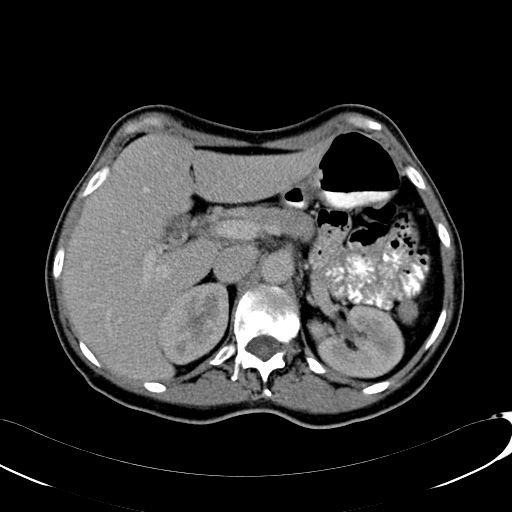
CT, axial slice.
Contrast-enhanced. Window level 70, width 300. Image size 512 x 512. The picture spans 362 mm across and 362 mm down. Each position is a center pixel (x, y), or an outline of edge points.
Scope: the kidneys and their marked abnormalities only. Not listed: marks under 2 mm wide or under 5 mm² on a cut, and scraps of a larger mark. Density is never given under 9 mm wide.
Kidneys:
Right kidney tissue: outline (210, 283) (216, 283) (213, 285) (219, 286) (224, 290) (227, 288) (229, 296) (229, 320) (227, 328) (222, 337) (215, 345) (207, 353) (199, 357) (197, 359) (198, 360) (194, 360) (188, 364) (182, 365) (172, 363) (174, 361) (165, 354) (160, 346) (158, 339) (160, 323) (173, 303) (186, 291) (199, 286) (209, 285). Left kidney tissue: outline (356, 306) (367, 306) (379, 310) (384, 314) (388, 315) (395, 322) (404, 340) (404, 353) (400, 360) (392, 368) (384, 372) (382, 375) (372, 378) (362, 378) (345, 375) (330, 368) (320, 358) (317, 341) (309, 332) (309, 323) (313, 320) (319, 320) (322, 322) (324, 328) (330, 335) (338, 336) (344, 341) (350, 349) (353, 350) (356, 348) (361, 348) (365, 344) (365, 337) (361, 333) (356, 332) (353, 329) (348, 319) (349, 311), at the level of its middle third.
No focal abnormality is marked in either kidney on this image.